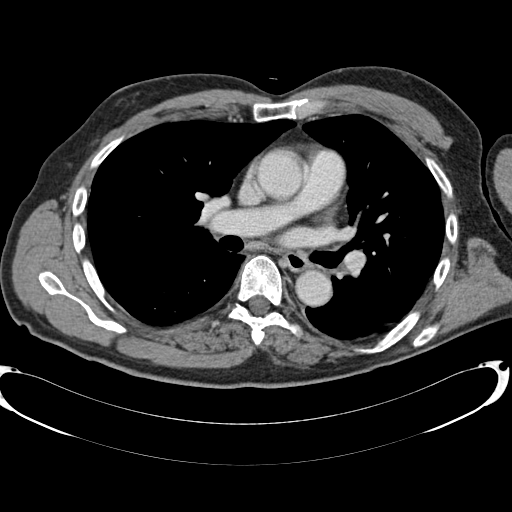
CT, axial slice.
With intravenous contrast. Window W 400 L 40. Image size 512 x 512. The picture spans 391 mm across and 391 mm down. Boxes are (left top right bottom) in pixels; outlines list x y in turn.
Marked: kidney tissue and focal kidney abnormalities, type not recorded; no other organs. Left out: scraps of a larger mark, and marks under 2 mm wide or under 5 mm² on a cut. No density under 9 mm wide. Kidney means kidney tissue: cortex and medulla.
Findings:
The slice lies above the level of the kidneys, by about 15 cm; no kidney tissue is cut.